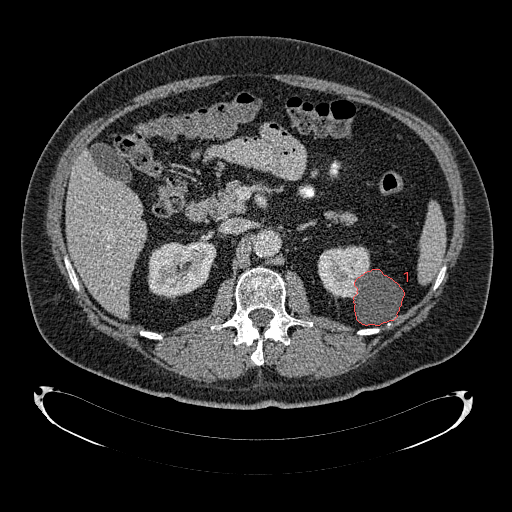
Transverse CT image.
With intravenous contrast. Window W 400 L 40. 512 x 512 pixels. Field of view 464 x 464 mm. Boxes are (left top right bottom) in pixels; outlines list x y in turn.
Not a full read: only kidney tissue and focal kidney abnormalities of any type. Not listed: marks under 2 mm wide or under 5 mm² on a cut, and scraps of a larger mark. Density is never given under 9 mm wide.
Right kidney tissue: outline (198 241 207 241 209 243 212 243 216 249 216 256 212 262 209 277 205 283 201 287 183 296 163 297 154 294 150 290 148 283 148 268 152 254 161 246 169 243 177 242 183 246 189 243 196 243), cut through its upper third. Left kidney tissue: outline (352 245 365 248 370 252 369 272 357 280 356 285 359 288 359 294 357 296 334 296 326 289 318 276 318 259 325 251 331 248 347 248).
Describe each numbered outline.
1. Abnormality of the left kidney, posterolateral part, 49 x 44 mm, mean about 0 HU, near water density, hypodense to the adjacent parenchyma (110 HU).